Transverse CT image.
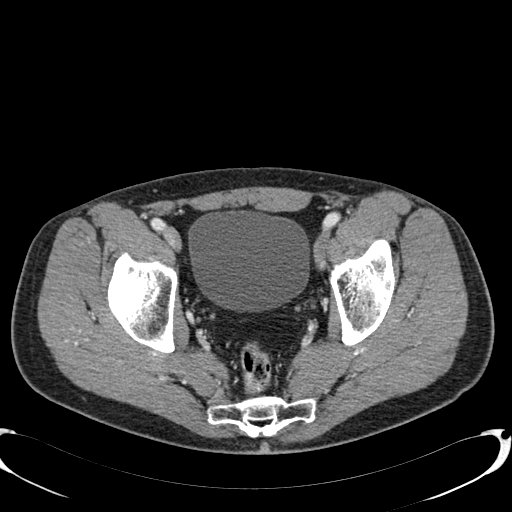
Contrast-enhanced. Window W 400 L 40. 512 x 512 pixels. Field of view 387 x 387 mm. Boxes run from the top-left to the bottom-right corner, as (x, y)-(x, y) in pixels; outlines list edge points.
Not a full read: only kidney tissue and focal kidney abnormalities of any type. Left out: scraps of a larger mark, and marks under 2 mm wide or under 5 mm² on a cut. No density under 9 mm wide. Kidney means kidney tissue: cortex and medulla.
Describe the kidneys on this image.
No kidney is on this slice, which lies roughly 19 cm below the level of the kidney.